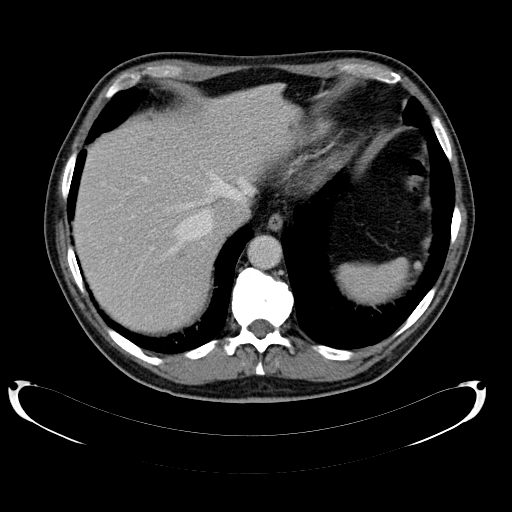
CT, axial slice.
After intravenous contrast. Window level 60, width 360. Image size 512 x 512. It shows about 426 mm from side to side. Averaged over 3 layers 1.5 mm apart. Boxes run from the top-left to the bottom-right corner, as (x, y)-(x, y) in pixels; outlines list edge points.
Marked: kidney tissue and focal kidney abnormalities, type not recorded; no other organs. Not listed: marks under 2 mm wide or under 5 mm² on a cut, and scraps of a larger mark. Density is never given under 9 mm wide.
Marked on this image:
The slice lies above the level of the kidneys, by about 3 cm; no kidney tissue is cut.